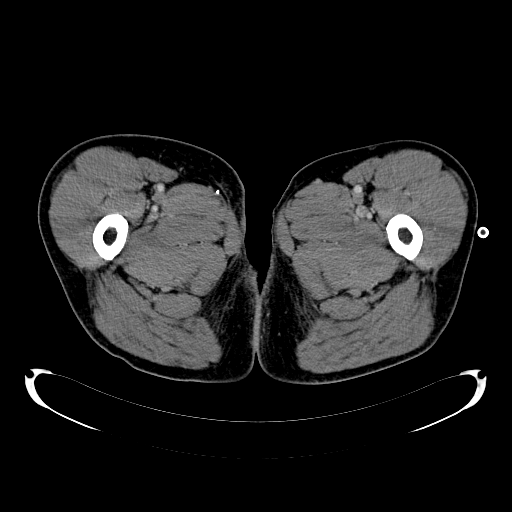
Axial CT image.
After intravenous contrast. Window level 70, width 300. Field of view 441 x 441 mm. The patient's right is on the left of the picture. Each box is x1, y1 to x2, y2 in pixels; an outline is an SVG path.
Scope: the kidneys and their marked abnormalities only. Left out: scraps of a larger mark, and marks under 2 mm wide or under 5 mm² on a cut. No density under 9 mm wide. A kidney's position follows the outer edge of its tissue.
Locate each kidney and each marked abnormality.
This slice is about 24 cm below the level of the kidneys and shows no kidney.